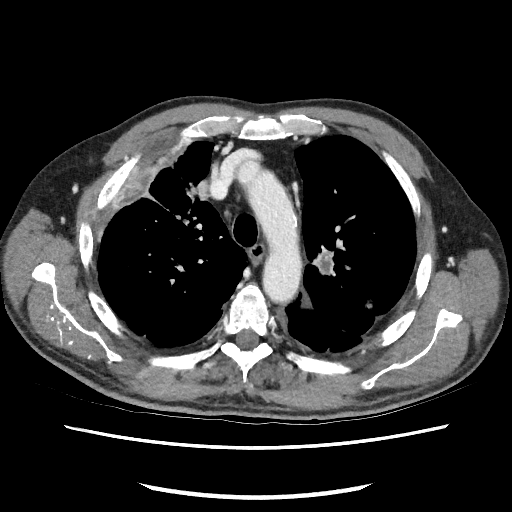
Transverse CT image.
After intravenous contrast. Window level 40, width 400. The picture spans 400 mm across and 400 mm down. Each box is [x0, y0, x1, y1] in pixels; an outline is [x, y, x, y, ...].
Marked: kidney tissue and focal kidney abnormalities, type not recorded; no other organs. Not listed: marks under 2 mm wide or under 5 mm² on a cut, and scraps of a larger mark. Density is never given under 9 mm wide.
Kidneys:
No kidney is on this slice, which lies about 17 cm above the level of the kidneys.